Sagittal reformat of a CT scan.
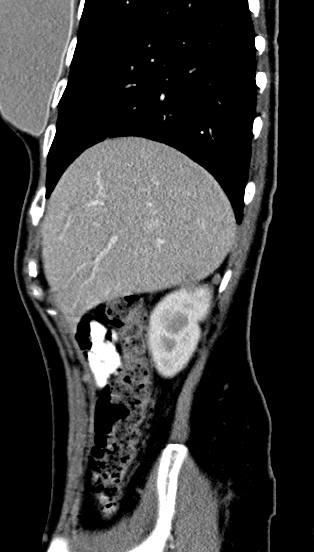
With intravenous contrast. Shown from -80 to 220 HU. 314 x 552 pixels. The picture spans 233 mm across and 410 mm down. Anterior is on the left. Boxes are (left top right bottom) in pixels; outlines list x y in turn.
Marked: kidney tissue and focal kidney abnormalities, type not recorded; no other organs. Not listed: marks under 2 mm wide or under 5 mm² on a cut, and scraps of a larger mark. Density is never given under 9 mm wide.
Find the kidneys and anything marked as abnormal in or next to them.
The right renal parenchyma is at (147 284 214 378).
Focal abnormality of the right kidney, at (188 283 194 291); seen only at its margin on this cut.